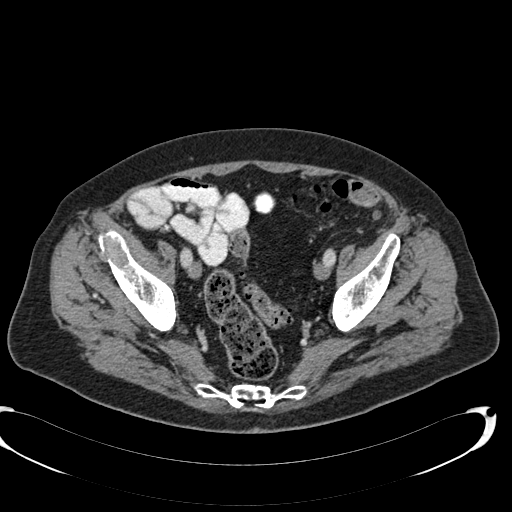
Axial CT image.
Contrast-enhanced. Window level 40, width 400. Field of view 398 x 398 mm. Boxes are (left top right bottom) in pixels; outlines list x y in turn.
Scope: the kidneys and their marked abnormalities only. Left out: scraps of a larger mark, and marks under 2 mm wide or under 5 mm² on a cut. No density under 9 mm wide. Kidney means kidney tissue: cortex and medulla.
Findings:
No kidney is on this slice, which lies roughly 14 cm below the level of the kidneys.